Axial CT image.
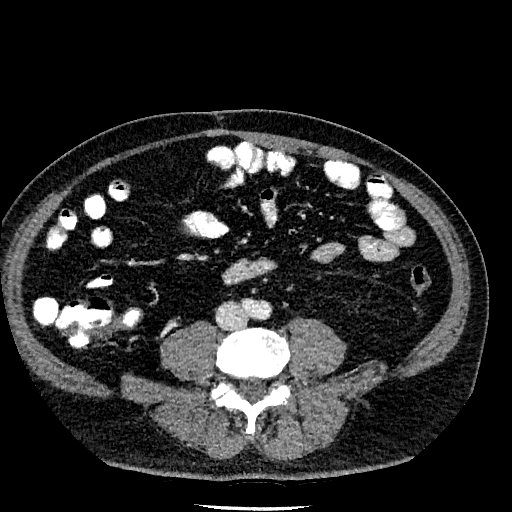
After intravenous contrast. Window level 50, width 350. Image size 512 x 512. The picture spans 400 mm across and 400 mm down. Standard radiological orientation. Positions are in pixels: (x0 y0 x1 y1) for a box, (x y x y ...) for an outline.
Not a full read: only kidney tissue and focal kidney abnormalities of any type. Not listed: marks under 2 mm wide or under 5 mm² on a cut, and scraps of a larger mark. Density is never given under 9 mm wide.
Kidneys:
This slice is less than 3 cm below the level of the kidney and shows no kidney.